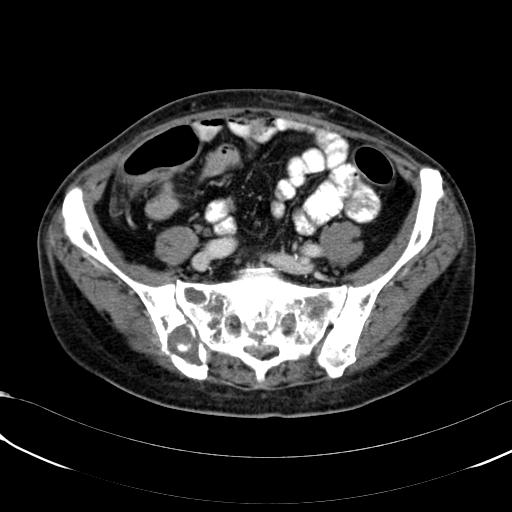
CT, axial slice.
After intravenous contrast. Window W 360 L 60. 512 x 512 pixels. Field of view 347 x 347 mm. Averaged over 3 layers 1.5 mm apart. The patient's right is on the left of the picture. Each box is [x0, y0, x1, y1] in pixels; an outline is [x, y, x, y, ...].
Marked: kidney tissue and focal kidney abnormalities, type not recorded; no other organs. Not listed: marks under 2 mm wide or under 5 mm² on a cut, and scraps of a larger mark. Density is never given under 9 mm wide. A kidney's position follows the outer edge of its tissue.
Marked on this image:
The slice lies below the level of the kidneys, by roughly 5 cm; no kidney tissue is cut.